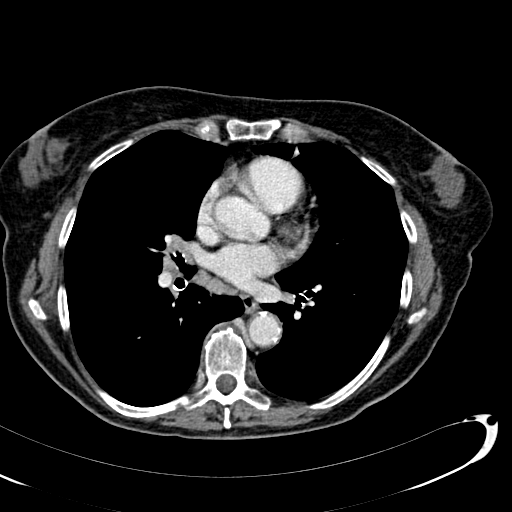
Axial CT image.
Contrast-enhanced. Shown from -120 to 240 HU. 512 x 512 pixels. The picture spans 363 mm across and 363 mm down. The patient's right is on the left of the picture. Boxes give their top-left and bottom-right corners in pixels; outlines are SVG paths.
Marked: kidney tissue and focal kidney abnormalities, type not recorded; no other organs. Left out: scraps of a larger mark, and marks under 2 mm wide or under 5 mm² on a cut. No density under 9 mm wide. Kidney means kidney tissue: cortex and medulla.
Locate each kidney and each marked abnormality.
No kidney is on this slice, which lies roughly 12 cm above the level of the kidneys.